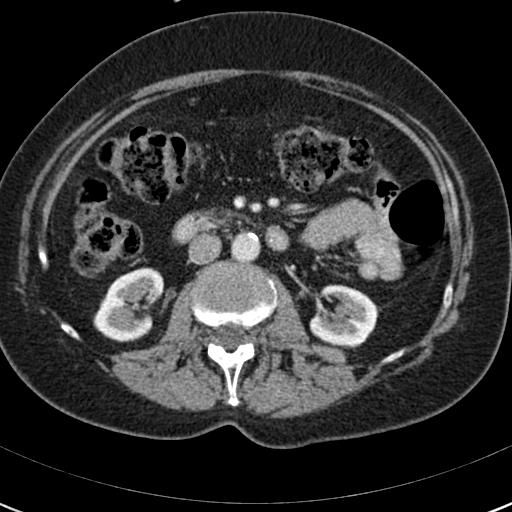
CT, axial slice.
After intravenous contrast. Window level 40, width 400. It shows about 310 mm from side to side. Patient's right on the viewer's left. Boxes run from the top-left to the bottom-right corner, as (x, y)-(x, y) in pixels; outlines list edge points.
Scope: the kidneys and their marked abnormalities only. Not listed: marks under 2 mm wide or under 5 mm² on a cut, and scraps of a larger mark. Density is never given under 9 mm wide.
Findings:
Right kidney tissue: outline (141, 268) (150, 268) (163, 276) (164, 286) (160, 297) (155, 299) (144, 298) (137, 303) (135, 309) (135, 314) (138, 318) (151, 318) (151, 327) (146, 334) (140, 338) (135, 338) (131, 340) (111, 338) (96, 329) (94, 319) (97, 316) (97, 312) (105, 298) (108, 296) (108, 292) (112, 286) (121, 277); the slice crosses its lower third. Left kidney tissue: outline (329, 285) (341, 285) (359, 290) (362, 293) (366, 294) (375, 305) (377, 312) (376, 325) (372, 330) (368, 332) (367, 337) (357, 345) (335, 344) (319, 337) (310, 328) (310, 322) (313, 317) (320, 315) (326, 318) (328, 313) (333, 312) (338, 305) (338, 301) (334, 296) (324, 296) (322, 294) (322, 290).
No focal abnormality is marked in either kidney on this image.